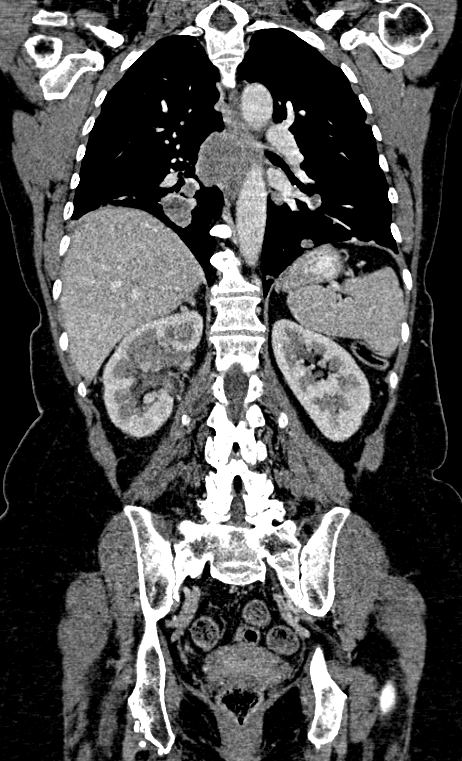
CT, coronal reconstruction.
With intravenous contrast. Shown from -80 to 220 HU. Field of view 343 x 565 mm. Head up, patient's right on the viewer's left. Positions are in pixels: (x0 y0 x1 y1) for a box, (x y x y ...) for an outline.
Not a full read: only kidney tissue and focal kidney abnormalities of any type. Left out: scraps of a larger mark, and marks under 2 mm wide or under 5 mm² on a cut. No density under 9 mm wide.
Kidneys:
Right kidney tissue: (102 308 205 440). Left kidney tissue: (269 318 373 442).
28 x 26 mm focal abnormality of the right kidney, lateral part, outline (151 329 156 330 159 337 160 346 162 348 162 356 151 363 136 363 128 356 127 346 129 344 141 339 147 333 148 330); attenuation near 65 HU, lower than the kidney tissue beside it (about 95 HU).
No focal abnormality is marked in the left kidney on this image.